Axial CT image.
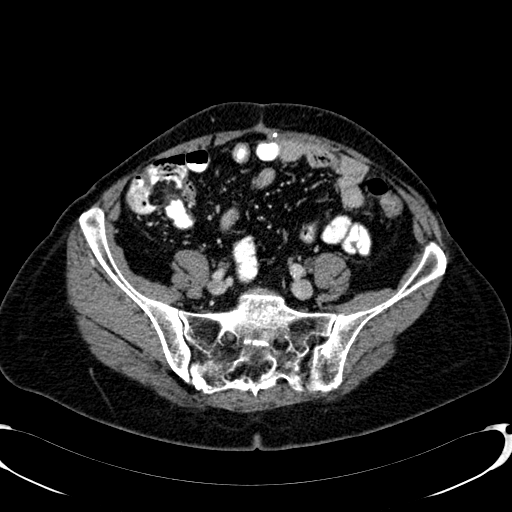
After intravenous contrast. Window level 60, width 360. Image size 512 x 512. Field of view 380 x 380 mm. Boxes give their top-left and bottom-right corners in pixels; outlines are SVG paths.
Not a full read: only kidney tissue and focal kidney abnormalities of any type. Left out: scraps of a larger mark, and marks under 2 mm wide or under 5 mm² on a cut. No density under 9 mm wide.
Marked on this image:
The slice lies below the level of the kidneys, by about 6 cm; no kidney tissue is cut.